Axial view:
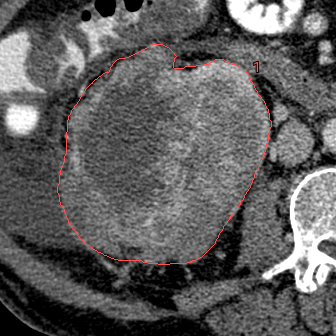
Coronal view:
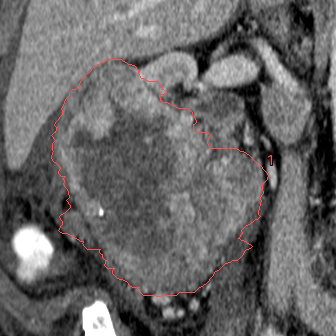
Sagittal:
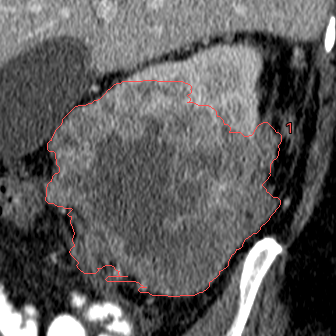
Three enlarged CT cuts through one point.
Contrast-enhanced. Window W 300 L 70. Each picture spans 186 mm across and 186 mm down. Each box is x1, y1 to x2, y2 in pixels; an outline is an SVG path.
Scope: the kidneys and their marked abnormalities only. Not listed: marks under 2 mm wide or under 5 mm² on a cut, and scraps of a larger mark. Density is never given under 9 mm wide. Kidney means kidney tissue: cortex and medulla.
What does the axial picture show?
Right kidney tissue: in two parts, outline M85 244H90L99 251H101L105 254L115 258L119 259H142L144 261L149 262H158L161 266H147L145 268L138 269L134 273H120L106 266Z and outline M262 156H264L263 164L261 166V169L256 179V182L253 186V189L249 197L246 200L245 204L242 207V209L236 217V219L231 225L230 228L217 239V235L221 230L222 226L239 204V202L242 199L243 195L249 187L253 177V174L256 170Z.
1. Focal lesion of the right kidney, 129 x 110 mm, about 50 HU inside.
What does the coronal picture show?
Right kidney tissue: in two parts, outline M174 50H185L191 53L195 59L197 76L190 82L181 83L166 91H161L160 87L156 83H147L139 78L137 74L138 70L144 69L154 59L158 58L164 53H170Z and x1=205 y1=140 x2=248 y2=155.
1. Focal lesion of the right kidney, 136 x 118 mm.
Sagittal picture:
Right kidney tissue: outline M238 43H247L252 47L258 48L261 53V71L256 87L259 98L257 105V114L261 118V121L255 135L248 139L243 138L241 135L228 134V128L222 125L221 121L218 118H216L214 112L209 108L184 104L188 99V98L182 94L189 92V87L181 83H124L122 85H117L118 82L128 77H133L153 66L165 62L181 61L208 47H215L218 45H236Z.
1. The right kidney has a focal lesion of 134 x 123 mm.
The focal lesion at x1=58 y1=45 x2=271 y2=264 (axial), x1=52 y1=60 x2=268 y2=296 (coronal) and x1=46 y1=81 x2=281 y2=296 (sagittal) is one and the same: right kidney, transverse 118 mm, AP 129 mm, craniocaudal 130 mm.